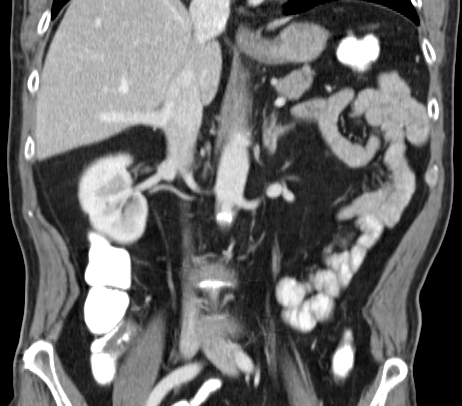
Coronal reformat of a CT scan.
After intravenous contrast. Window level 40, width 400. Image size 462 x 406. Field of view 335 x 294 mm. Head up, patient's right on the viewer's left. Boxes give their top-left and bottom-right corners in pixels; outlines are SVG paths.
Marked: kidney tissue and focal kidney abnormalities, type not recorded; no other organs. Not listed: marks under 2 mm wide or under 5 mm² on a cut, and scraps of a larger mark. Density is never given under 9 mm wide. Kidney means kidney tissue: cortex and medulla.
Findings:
Right kidney tissue: outline M112 155H127L131 158V164L128 171L132 180V187L136 192L144 195L147 201V219L143 234L133 244L127 245L119 243L100 231L98 228H96L84 210V207L80 199V184L82 180V175L97 160Z. No left kidney on this image.
The right kidney shows no marked focal abnormality here.